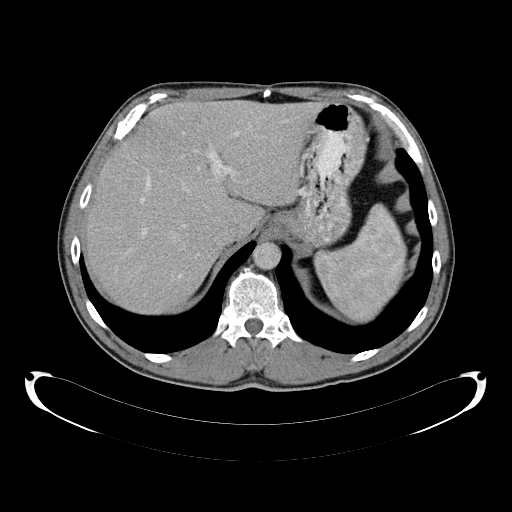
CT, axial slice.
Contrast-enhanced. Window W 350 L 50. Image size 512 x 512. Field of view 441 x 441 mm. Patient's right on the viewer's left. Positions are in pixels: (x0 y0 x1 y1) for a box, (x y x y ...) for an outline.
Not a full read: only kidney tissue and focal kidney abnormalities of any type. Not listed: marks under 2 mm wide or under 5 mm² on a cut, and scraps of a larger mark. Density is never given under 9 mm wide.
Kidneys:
This slice is less than 3 cm above the level of the kidneys and shows no kidney.